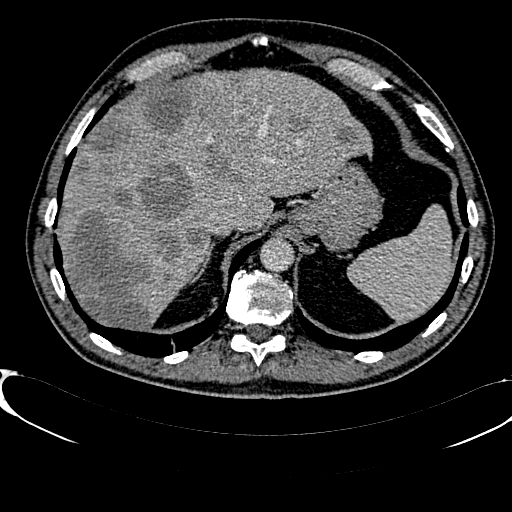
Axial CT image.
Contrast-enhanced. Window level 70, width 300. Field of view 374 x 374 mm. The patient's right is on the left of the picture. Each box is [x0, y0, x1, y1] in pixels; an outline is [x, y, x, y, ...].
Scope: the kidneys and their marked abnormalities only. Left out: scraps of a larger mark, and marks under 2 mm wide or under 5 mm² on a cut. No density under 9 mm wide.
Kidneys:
The slice lies above the level of the kidneys, by less than 3 cm; no kidney tissue is cut.